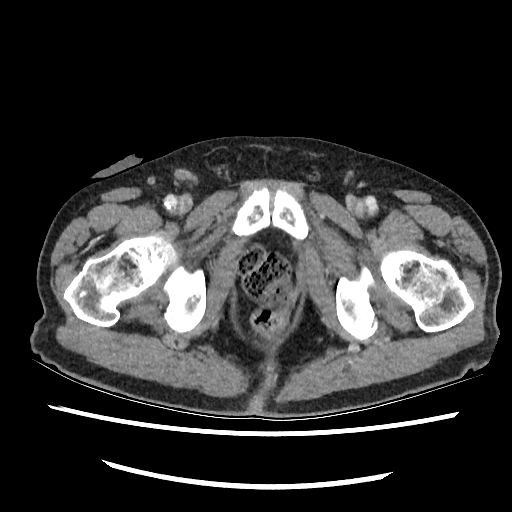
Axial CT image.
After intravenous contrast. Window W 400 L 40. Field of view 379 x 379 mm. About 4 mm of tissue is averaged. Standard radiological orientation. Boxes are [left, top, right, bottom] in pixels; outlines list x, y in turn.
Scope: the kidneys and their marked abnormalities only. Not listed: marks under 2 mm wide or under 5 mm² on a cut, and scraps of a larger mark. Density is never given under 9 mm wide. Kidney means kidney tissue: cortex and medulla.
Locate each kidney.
This slice is roughly 21 cm below the level of the kidneys and shows no kidney.
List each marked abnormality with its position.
None.